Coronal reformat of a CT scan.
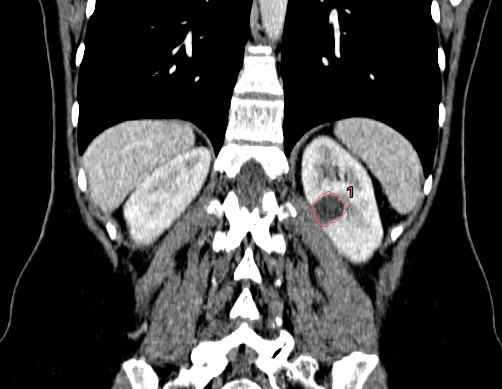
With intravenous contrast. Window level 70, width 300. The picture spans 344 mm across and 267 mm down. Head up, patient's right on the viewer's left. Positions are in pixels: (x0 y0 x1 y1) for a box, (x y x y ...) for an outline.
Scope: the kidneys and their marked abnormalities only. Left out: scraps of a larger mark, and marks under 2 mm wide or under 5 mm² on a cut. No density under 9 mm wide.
Right kidney (121 145 214 249). Left kidney tissue: outline (317 136 326 136 328 138 332 138 335 140 347 153 360 162 370 175 381 219 383 240 381 242 379 249 364 265 356 265 351 261 346 260 335 247 329 236 323 230 323 226 327 225 331 221 334 221 343 213 345 208 343 202 334 195 328 193 326 195 323 195 315 205 312 205 305 196 301 173 303 159 302 152 305 147).
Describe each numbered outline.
1. 2.2 x 2.1 cm abnormality of the left kidney, medial part, about 5 HU inside, darker than the nearby kidney tissue (about 155 HU).